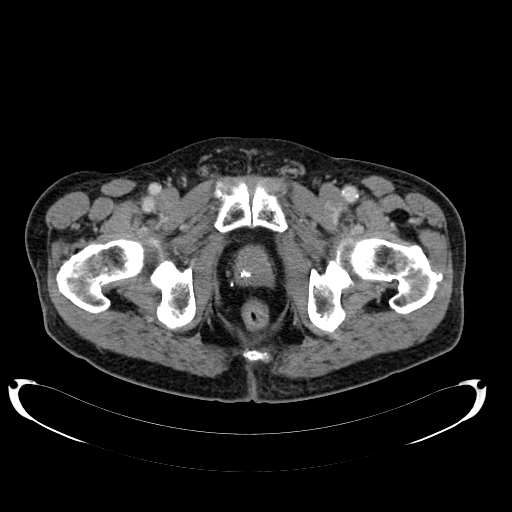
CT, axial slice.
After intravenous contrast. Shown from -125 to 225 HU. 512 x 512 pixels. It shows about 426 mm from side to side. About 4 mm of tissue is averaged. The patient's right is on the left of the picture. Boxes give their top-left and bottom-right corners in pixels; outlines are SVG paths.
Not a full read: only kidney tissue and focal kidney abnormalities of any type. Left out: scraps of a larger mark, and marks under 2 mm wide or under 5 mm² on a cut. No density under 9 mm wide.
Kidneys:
This slice is roughly 18 cm below the level of the kidneys and shows no kidney.